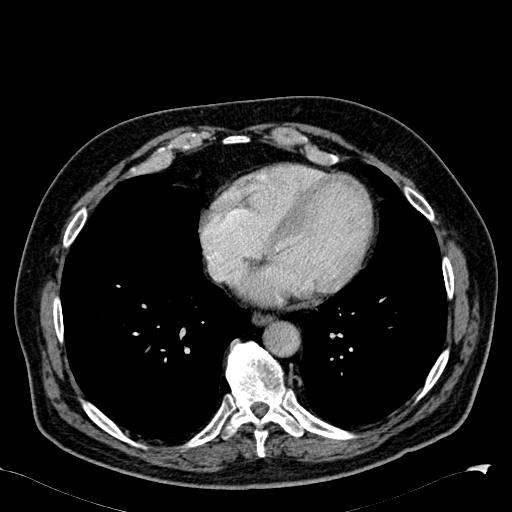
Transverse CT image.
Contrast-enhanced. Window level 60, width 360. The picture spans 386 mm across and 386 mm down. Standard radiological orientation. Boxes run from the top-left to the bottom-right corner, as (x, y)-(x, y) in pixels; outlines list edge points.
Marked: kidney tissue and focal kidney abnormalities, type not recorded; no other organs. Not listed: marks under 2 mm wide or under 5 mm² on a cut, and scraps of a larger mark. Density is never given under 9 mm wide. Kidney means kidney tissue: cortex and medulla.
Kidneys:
No kidney is on this slice, which lies roughly 11 cm above the level of the kidney.